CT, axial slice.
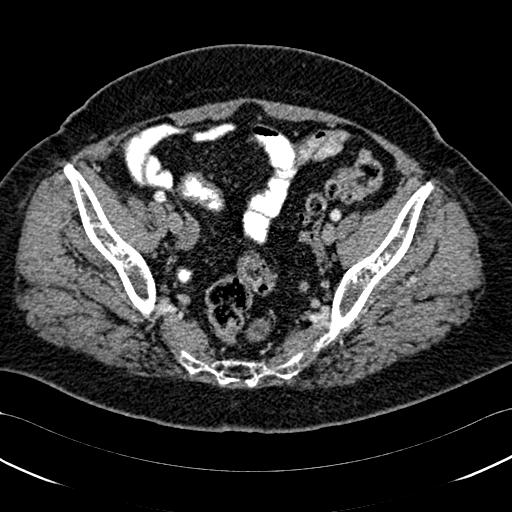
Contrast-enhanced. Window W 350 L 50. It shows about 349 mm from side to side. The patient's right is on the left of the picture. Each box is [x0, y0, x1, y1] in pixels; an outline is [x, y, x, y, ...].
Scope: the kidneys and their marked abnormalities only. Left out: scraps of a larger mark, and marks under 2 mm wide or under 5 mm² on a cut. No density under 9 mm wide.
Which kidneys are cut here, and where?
The slice lies below the level of the kidneys, by about 10 cm; no kidney tissue is cut.
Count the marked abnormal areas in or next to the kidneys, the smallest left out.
None.